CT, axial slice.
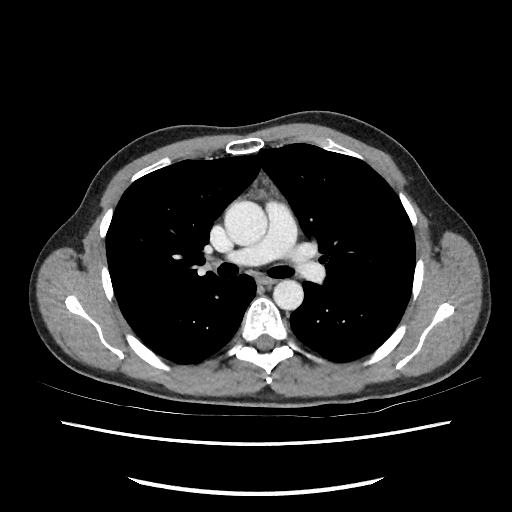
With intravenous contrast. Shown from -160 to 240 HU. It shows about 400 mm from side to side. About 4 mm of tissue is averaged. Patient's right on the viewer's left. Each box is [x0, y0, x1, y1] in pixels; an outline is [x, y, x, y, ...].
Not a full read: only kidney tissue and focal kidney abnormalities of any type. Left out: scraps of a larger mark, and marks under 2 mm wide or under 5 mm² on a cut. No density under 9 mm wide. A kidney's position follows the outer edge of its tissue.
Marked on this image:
This slice is roughly 17 cm above the level of the kidneys and shows no kidney.